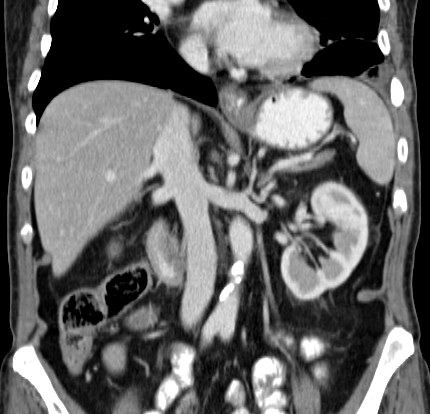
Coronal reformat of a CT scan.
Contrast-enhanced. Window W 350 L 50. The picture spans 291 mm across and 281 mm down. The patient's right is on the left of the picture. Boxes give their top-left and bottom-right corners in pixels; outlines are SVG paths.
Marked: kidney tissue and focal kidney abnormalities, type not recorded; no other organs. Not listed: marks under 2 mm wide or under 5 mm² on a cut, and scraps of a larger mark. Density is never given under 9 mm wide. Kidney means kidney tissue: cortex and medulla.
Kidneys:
The right kidney is not seen on this cut. Left kidney tissue: outline M326 182L338 183L347 187L359 200L361 207L366 212L368 221L367 247L361 258V261L349 276V278L340 287L334 290H328L324 292L315 301H299L284 282L283 276L281 274V260L283 257L284 250L288 246L294 245L299 250L306 264L313 270H314L319 266L320 260H325L328 257L329 252L334 247V236L331 231L334 230L337 227L333 226L330 222H327L323 227H319L315 220L312 206V195L315 189L319 185Z.
The left kidney shows no marked lesion here.